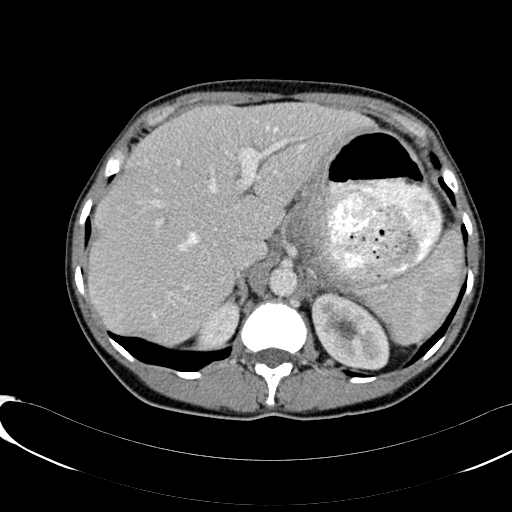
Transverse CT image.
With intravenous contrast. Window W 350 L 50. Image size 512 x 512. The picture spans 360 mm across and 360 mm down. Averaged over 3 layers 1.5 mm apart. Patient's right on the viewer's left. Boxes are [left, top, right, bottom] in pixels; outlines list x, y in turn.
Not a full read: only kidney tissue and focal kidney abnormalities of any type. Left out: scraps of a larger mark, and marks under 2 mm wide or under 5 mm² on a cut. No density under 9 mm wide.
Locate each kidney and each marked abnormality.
Right kidney tissue: outline [230, 303, 235, 304, 239, 309, 238, 324, 236, 325, 235, 331, 233, 332, 232, 336, 222, 347, 199, 348, 198, 337, 201, 333, 203, 324, 216, 310], cut through its upper third. Left kidney tissue: outline [324, 294, 334, 294, 335, 296, 340, 296, 344, 297, 345, 299, 351, 300, 352, 302, 358, 304, 362, 309, 366, 310, 380, 324, 388, 340, 388, 360, 387, 363, 380, 368, 381, 369, 360, 369, 357, 367, 348, 366, 347, 364, 340, 363, 335, 358, 331, 357, 329, 352, 323, 347, 320, 339, 317, 336, 316, 330, 314, 329, 312, 309, 314, 302], cut through its upper third.
No focal abnormality is marked in either kidney on this image.